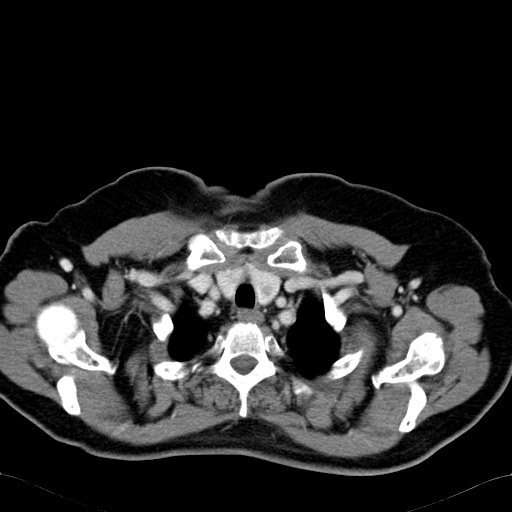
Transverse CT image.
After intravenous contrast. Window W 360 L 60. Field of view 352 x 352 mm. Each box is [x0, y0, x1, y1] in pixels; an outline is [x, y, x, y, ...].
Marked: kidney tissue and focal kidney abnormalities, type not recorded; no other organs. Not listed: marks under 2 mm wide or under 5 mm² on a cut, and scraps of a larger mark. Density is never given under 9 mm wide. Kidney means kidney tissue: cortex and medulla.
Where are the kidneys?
The slice lies above the level of the kidney, by roughly 24 cm; no kidney tissue is cut.
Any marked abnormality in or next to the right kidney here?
No.
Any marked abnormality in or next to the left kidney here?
No.